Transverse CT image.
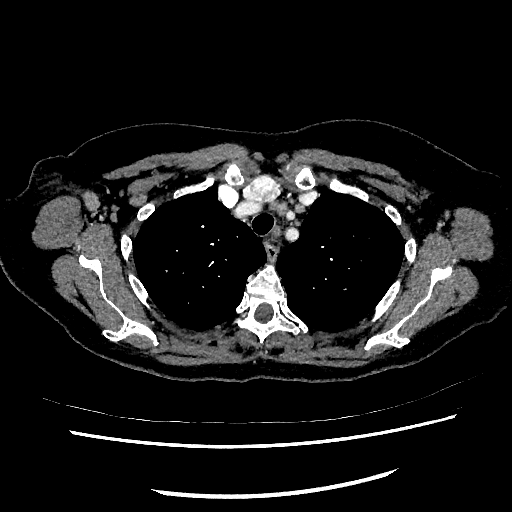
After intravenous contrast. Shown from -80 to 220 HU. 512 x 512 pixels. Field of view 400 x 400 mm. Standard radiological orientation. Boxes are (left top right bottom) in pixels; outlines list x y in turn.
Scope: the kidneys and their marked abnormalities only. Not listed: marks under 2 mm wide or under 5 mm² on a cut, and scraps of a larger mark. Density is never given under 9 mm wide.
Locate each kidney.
The slice lies above the level of the kidneys, by roughly 20 cm; no kidney tissue is cut.
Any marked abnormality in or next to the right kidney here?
No.
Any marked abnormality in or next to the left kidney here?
No.